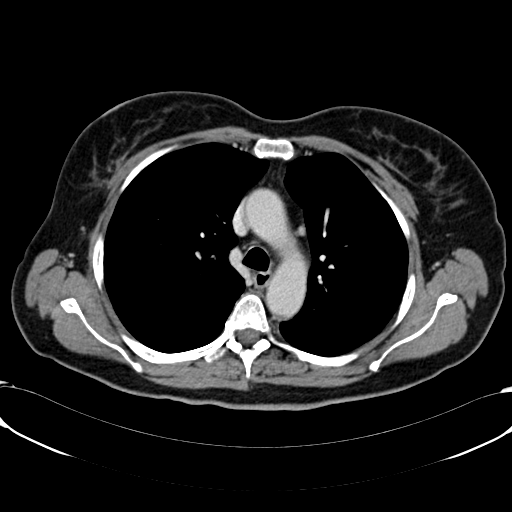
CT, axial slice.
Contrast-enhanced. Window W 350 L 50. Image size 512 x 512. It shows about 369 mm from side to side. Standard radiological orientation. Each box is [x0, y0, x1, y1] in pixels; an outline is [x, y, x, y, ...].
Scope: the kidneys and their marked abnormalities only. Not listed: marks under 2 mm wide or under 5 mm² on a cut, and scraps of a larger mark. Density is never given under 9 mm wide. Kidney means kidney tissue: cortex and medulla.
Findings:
This slice is about 17 cm above the level of the kidneys and shows no kidney.